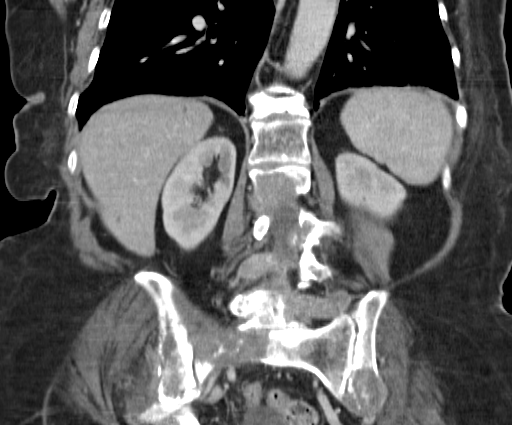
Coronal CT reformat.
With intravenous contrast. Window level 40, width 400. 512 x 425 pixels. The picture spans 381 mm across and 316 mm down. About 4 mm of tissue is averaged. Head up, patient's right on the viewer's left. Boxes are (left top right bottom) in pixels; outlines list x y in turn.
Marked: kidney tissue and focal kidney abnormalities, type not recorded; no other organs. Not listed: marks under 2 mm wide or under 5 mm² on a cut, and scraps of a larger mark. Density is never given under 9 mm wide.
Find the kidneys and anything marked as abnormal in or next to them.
The right renal parenchyma is at (160 135 238 252). The left renal parenchyma is at (334 149 408 222).
No focal abnormality is marked in either kidney on this image.